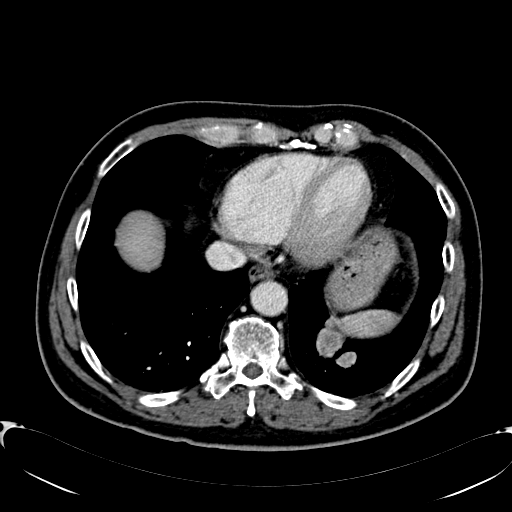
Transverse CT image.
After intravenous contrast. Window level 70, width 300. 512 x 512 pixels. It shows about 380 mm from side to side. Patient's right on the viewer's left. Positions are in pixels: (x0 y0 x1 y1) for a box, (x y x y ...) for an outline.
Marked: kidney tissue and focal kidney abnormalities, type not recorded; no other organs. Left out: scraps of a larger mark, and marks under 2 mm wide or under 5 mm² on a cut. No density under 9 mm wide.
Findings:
The slice lies above the level of the kidney, by roughly 6 cm; no kidney tissue is cut.